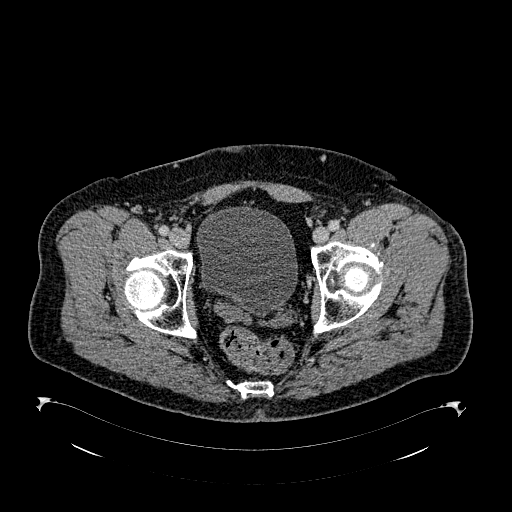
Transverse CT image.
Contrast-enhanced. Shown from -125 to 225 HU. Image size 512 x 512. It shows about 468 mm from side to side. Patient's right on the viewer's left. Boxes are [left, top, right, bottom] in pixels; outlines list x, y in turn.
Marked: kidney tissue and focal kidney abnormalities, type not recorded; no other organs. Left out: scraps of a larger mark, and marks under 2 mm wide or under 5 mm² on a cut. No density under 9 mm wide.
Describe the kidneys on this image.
This slice is roughly 20 cm below the level of the kidneys and shows no kidney.